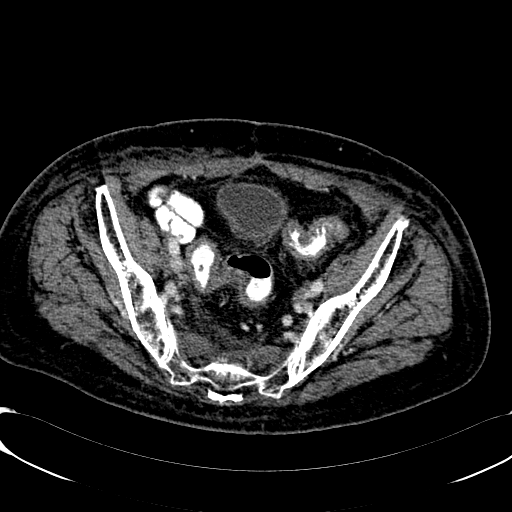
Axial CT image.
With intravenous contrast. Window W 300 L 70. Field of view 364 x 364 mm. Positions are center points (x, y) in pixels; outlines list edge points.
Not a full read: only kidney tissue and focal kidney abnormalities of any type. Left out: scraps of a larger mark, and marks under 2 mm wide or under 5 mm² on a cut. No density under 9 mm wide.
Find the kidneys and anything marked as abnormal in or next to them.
No kidney is on this slice, which lies about 9 cm below the level of the kidneys.